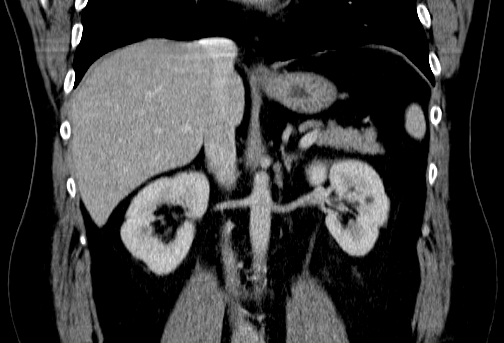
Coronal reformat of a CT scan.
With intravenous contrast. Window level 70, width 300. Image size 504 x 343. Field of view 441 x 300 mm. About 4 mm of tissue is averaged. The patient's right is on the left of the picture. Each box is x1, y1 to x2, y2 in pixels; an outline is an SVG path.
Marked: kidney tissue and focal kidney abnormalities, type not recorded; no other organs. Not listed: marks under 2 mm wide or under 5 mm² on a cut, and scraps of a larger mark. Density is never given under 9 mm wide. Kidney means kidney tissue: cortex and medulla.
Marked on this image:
The right renal parenchyma is at x1=119 y1=171 x2=211 y2=276. Left kidney tissue: in two parts, outline M313 165H326L327 166V173L325 177V181L323 183L314 184L310 182L308 170Z and outline M337 161H356L363 163L373 169L381 180L383 191L389 203V209L375 242L371 249L362 255H349L333 237L326 223L327 215L333 210L338 211L346 221H348L353 215L358 213V210L354 205L348 199L344 197L340 199L338 197V194L330 185L331 180L329 176V169L331 164Z.
8 x 7 mm abnormality of the left kidney, at x1=364 y1=194 x2=375 y2=205.